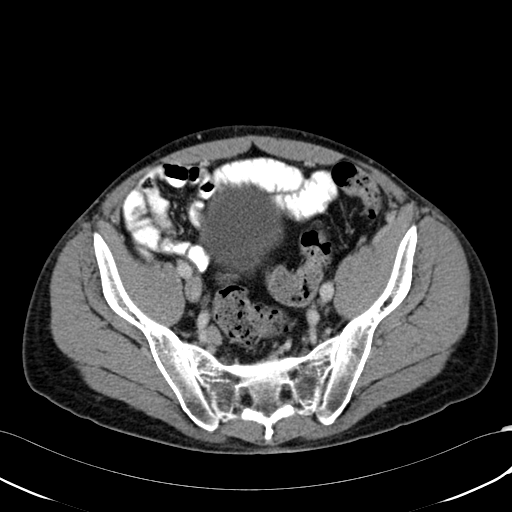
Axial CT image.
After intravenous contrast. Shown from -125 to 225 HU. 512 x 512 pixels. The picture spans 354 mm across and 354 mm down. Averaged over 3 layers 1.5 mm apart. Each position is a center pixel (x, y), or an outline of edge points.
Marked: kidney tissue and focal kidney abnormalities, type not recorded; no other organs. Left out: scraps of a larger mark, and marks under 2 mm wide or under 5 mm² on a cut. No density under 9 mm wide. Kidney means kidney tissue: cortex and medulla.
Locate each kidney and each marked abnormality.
This slice is about 9 cm below the level of the kidneys and shows no kidney.